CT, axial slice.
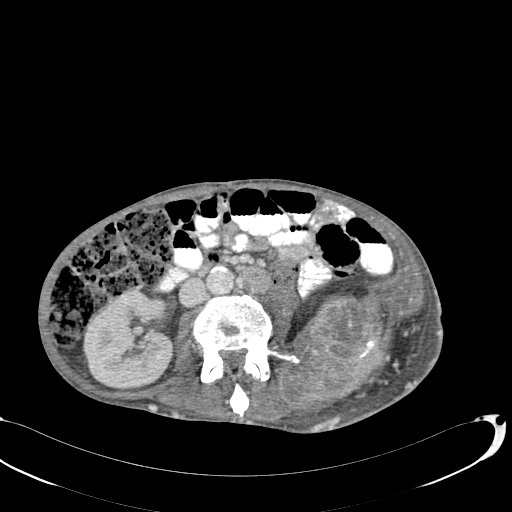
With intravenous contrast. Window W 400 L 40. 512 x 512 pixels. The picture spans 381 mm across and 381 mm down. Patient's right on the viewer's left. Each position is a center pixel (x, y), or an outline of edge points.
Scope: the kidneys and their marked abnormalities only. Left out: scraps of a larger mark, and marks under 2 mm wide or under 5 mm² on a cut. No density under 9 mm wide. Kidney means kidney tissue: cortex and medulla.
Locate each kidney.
Right kidney tissue: outline (128, 291) (140, 292) (150, 300) (159, 300) (163, 302) (164, 312) (161, 318) (151, 320) (148, 323) (137, 320) (135, 313) (132, 314) (129, 317) (130, 321) (128, 323) (128, 325) (134, 335) (133, 346) (130, 349) (127, 349) (119, 357) (122, 359) (135, 361) (136, 356) (142, 354) (145, 356) (145, 359) (149, 355) (140, 347) (143, 343) (143, 337) (149, 332) (150, 329) (154, 329) (156, 332) (162, 332) (171, 341) (173, 344) (173, 349) (169, 362) (156, 380) (148, 384) (141, 384) (133, 388) (123, 390) (115, 389) (101, 383) (91, 373) (84, 346) (86, 331) (89, 324) (119, 296); the slice crosses its middle third. The left kidney is absent.
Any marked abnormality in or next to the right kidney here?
No. No focal lesion is recorded in the right kidney on this cut.
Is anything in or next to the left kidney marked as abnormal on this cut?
No.